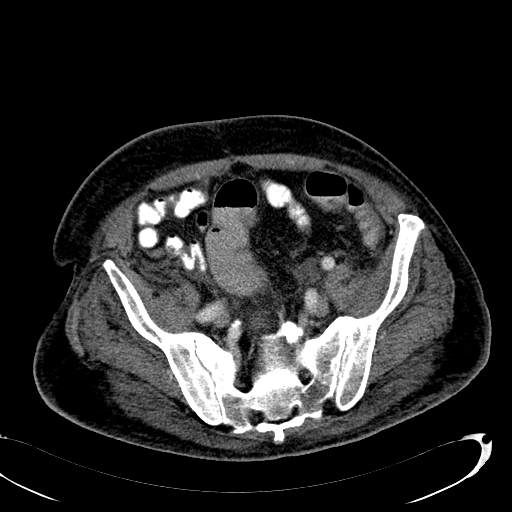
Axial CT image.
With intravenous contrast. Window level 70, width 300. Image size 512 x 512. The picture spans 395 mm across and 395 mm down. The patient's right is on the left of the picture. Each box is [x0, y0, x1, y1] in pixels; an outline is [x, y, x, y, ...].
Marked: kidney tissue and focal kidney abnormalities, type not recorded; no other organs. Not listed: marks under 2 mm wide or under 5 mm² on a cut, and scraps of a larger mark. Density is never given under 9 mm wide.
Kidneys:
This slice is roughly 5 cm below the level of the kidneys and shows no kidney.